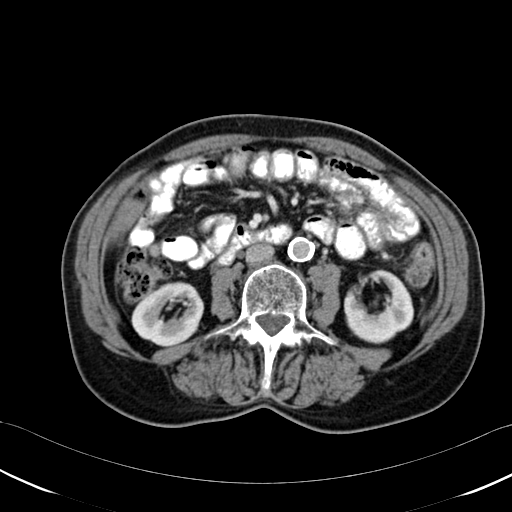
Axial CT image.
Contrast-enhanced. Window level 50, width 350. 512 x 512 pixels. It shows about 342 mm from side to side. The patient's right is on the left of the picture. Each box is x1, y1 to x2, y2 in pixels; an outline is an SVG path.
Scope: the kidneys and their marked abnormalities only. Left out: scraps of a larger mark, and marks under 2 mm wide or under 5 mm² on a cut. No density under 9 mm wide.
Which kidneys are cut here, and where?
Right kidney tissue: outline M171 283H186L192 286L198 293L201 300L203 301L204 312L203 316L202 314L201 319L199 320L198 329L193 333L192 337L188 338L183 343L175 344L172 346H162L156 343H151L149 340H145L144 338H142L136 332L132 325L131 316L133 315L136 307L141 303L142 299L145 296L155 292L160 287Z. Left kidney tissue: outline M374 271H388L394 274L396 277L400 278L401 282L404 284L407 291L410 293V297L412 298V304L414 307L412 323L403 331L398 332L391 340L384 341L383 343H371L370 341L364 340L363 338L353 334L352 330L347 325L346 315L344 314V299L352 290H356V298L364 305L365 309L369 313L376 314L385 309L389 299L391 298V291L382 281L371 280L370 274Z.
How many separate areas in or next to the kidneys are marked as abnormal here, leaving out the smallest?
None.
No focal abnormality is marked in either kidney on this image.